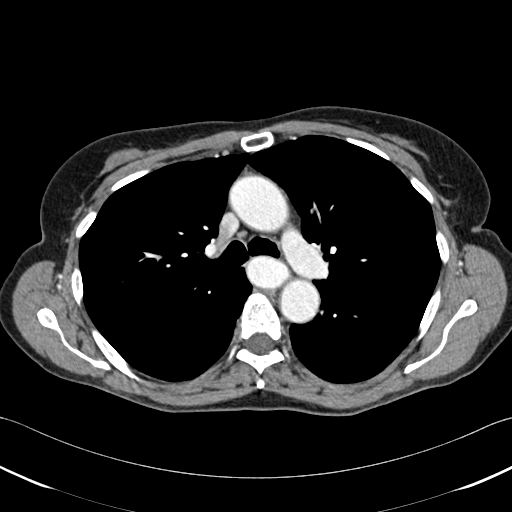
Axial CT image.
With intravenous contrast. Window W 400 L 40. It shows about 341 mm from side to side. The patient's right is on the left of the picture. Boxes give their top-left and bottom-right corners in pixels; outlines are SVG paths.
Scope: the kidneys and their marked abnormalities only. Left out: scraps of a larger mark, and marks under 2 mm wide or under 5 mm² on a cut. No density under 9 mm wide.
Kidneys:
The slice lies above the level of the kidneys, by about 14 cm; no kidney tissue is cut.